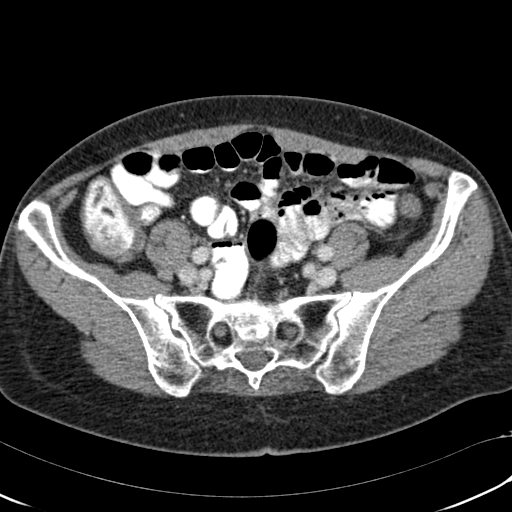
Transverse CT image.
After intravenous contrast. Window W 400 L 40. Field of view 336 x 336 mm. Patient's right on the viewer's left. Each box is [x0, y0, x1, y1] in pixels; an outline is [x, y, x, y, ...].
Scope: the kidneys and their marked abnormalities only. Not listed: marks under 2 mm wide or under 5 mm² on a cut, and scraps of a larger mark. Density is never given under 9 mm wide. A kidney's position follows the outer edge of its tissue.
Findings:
No kidney is on this slice, which lies roughly 7 cm below the level of the kidneys.